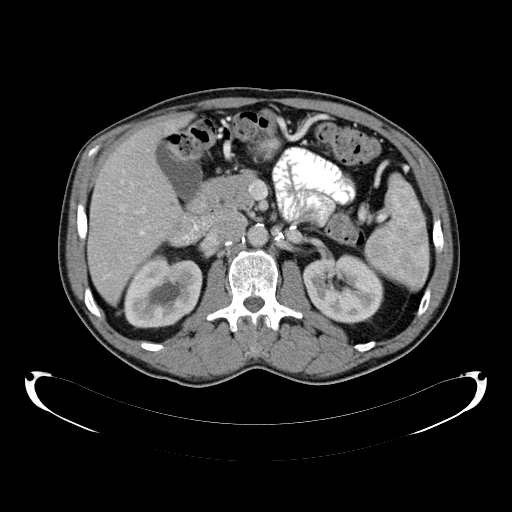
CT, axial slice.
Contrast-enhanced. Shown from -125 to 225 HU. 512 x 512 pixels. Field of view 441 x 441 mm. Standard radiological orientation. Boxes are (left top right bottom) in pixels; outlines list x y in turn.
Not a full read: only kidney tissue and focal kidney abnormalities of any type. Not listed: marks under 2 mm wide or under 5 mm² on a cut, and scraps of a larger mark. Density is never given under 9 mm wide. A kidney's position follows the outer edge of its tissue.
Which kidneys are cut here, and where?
Right kidney tissue: (122 255 204 329). Left kidney (302 253 385 325).
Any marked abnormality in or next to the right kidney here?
None to list on this cut.
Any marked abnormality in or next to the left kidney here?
No. No focal abnormality is recorded in the left kidney on this cut.